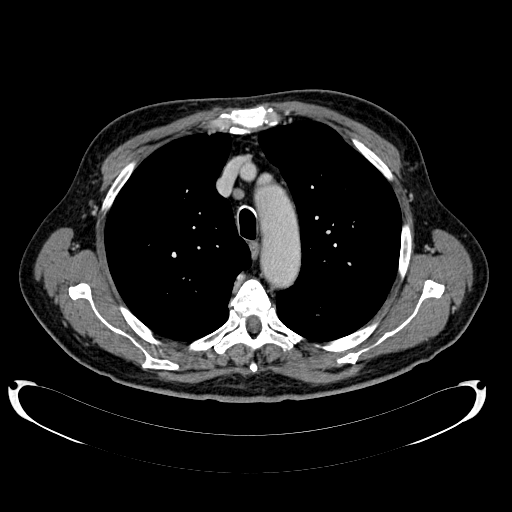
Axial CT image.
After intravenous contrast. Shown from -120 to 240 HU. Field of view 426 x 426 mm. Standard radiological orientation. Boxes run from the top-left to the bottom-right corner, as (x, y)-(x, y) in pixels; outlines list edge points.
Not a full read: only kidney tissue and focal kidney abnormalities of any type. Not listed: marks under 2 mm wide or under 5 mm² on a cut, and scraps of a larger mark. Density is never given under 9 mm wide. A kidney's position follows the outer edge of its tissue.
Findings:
No kidney is on this slice, which lies about 20 cm above the level of the kidneys.